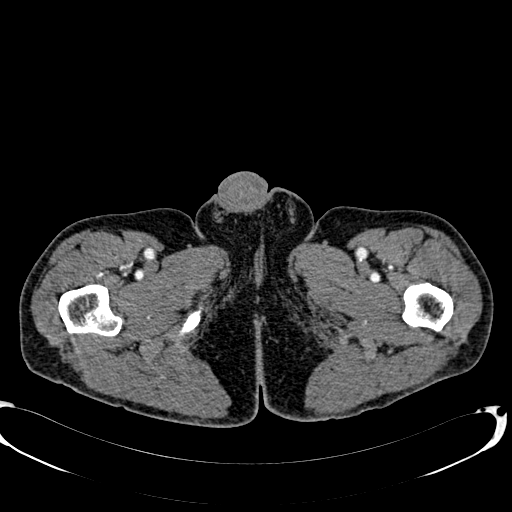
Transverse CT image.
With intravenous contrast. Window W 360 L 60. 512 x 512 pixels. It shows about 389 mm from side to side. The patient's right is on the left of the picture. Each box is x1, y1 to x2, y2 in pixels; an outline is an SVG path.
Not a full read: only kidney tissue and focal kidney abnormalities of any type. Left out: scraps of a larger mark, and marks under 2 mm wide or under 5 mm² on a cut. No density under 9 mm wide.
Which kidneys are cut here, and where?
This slice is roughly 24 cm below the level of the kidney and shows no kidney.
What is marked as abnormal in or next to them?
None.